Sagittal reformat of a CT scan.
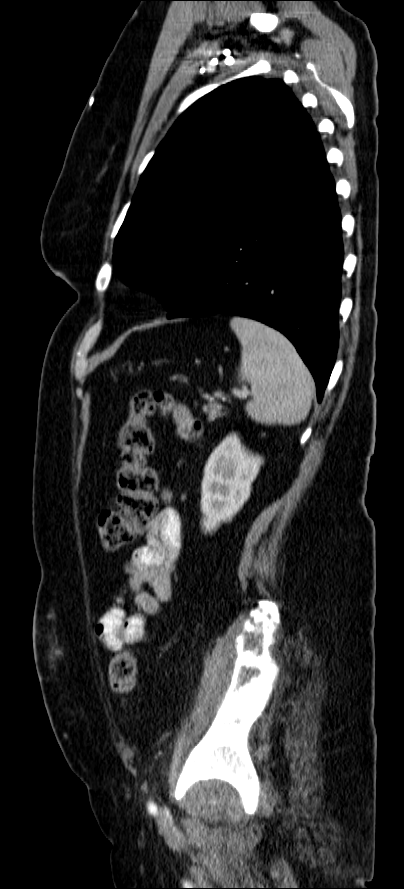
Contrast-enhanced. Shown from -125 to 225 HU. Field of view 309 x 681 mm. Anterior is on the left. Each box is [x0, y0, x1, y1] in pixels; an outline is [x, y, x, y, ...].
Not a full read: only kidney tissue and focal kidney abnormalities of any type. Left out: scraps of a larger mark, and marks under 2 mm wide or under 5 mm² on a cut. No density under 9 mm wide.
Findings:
Left kidney tissue: outline [229, 434, 238, 435, 244, 449, 254, 456, 262, 458, 262, 462, 259, 466, 257, 475, 252, 483, 252, 489, 248, 500, 244, 505, 240, 507, 235, 517, 232, 520, 219, 525, 212, 532, 205, 532, 203, 529, 203, 519, 201, 514, 202, 507, 200, 505, 202, 500, 201, 485, 204, 478, 205, 467, 212, 451].
No abnormality is recorded in the left kidney on this cut.